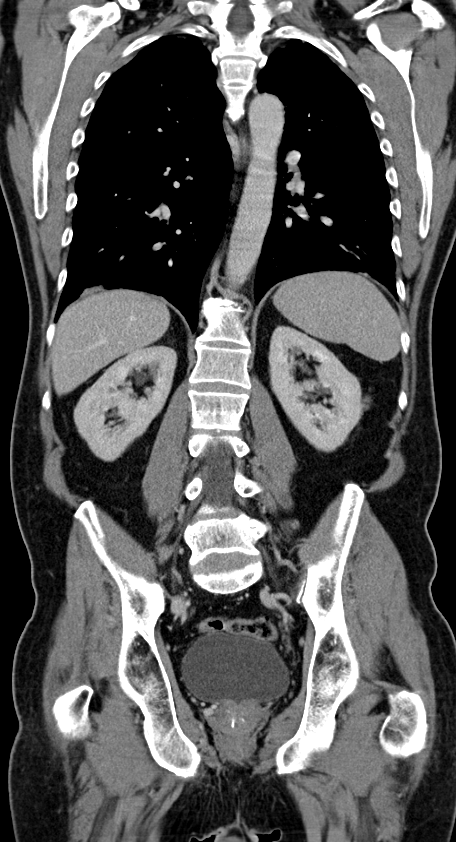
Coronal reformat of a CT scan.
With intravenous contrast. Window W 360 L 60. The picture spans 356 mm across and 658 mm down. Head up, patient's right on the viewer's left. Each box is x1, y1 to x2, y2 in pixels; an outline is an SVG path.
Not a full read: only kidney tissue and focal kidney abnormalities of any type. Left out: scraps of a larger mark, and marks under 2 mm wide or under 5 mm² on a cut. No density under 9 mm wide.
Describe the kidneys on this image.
Right kidney tissue: outline M158 345L172 348L176 354L172 383L163 406L147 426L144 432L118 458L112 461L105 460L95 454L85 439L84 435L77 430V425L74 418L76 405L86 391L98 380L108 368L116 362L135 351L148 349L150 347Z. Left kidney tissue: outline M278 326L291 327L323 345L333 354L360 385V394L362 402V411L360 416L344 442L338 448L331 452H325L316 448L300 433L285 413L281 403L278 400L272 388L270 378L269 351L272 336Z.
Left renal focal abnormality, at x1=361 y1=396 x2=372 y2=403; seen only at its margin on this cut.
No focal abnormality is recorded in the right kidney on this cut.